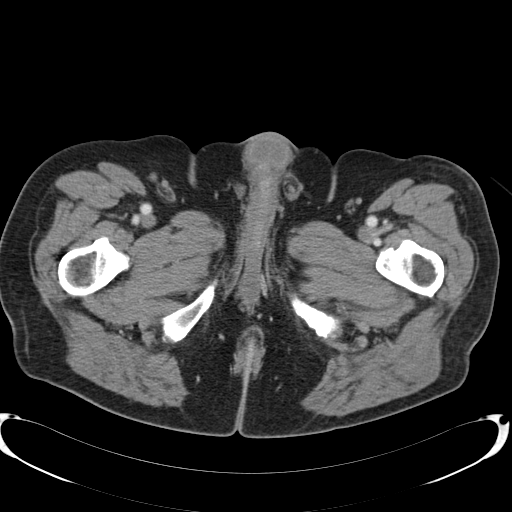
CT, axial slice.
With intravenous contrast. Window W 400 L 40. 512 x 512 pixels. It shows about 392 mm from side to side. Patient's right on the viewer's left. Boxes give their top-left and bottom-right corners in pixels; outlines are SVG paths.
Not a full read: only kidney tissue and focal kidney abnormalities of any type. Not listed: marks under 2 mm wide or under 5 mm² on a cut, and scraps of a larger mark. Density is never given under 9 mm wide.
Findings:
The slice lies below the level of the kidneys, by roughly 21 cm; no kidney tissue is cut.